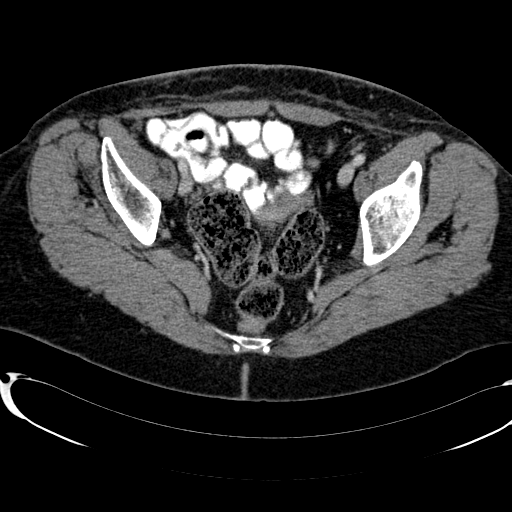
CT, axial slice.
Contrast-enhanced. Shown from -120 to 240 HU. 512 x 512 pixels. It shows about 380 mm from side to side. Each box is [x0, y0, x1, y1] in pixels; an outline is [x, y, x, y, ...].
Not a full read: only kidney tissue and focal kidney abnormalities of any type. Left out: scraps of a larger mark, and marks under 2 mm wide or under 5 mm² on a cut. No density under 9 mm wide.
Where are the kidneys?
The slice lies below the level of the kidneys, by roughly 10 cm; no kidney tissue is cut.
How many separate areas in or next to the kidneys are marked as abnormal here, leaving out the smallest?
None.